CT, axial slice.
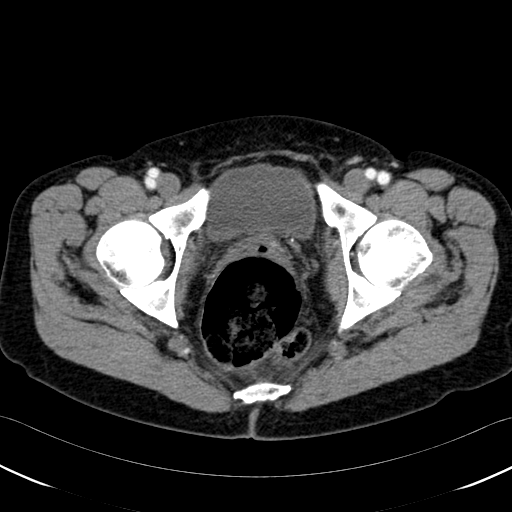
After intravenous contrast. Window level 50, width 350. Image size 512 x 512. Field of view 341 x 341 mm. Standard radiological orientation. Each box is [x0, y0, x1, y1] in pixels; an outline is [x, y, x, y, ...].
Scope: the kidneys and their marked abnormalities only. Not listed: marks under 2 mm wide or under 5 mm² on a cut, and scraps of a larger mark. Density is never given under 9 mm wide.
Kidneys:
This slice is roughly 18 cm below the level of the kidneys and shows no kidney.